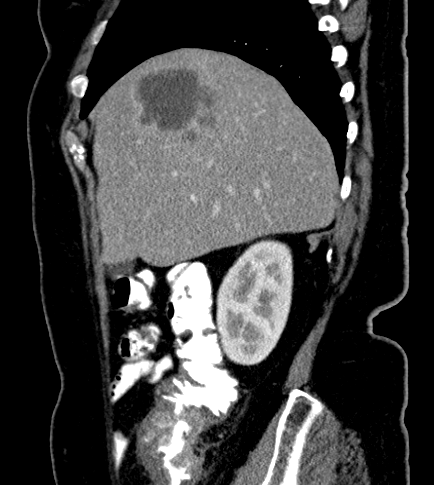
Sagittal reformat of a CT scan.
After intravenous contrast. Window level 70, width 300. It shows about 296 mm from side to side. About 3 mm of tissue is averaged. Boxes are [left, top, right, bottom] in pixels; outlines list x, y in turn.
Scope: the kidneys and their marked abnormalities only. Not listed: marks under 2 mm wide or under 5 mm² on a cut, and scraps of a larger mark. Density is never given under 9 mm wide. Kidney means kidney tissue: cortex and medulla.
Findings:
Right kidney tissue: outline [262, 241, 279, 242, 285, 245, 290, 252, 292, 259, 292, 289, 289, 313, 283, 328, 283, 332, 276, 345, 267, 357, 260, 363, 254, 365, 241, 365, 233, 362, 228, 357, 221, 343, 220, 334, 217, 329, 218, 293, 225, 276, 239, 257, 249, 247].